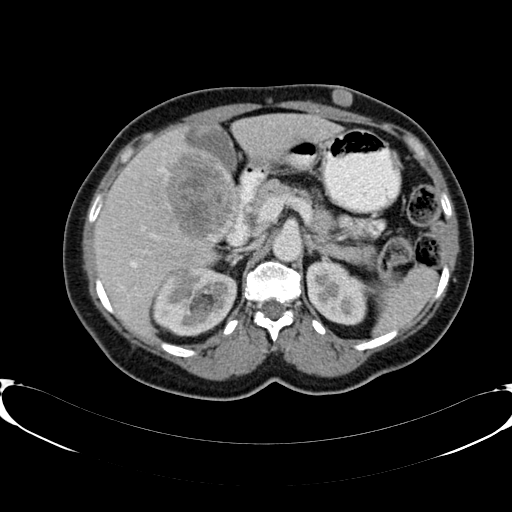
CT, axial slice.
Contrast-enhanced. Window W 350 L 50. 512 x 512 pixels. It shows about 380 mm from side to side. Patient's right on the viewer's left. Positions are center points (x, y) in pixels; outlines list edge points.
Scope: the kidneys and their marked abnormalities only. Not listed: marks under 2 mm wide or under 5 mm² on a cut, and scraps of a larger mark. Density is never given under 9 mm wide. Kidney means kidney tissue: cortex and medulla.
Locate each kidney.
Right kidney tissue: outline (191, 268) (202, 268) (218, 275) (228, 277) (233, 280) (236, 287) (236, 292) (230, 310) (226, 317) (217, 326) (198, 335) (184, 336) (176, 334) (158, 323) (154, 316) (154, 307) (163, 285) (178, 271) (179, 274) (177, 277) (176, 284) (184, 292) (188, 294) (192, 292) (198, 280) (198, 278) (187, 270). Left kidney tissue: outline (318, 261) (329, 261) (330, 263) (340, 264) (348, 271) (348, 273) (351, 276) (356, 278) (364, 287) (366, 298) (366, 313) (364, 319) (361, 322) (357, 323) (356, 325) (344, 325) (343, 323) (330, 321) (324, 315) (319, 313) (315, 309) (311, 301) (309, 301) (309, 295) (307, 291) (307, 269) (311, 264) (317, 263), at the level of its upper pole.
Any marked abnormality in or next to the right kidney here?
Yes. The right kidney has a focal abnormality of 18 x 17 mm, anterior part, outline (182, 270) (187, 270) (198, 277) (198, 281) (195, 285) (195, 288) (192, 293) (190, 294) (183, 292) (176, 285) (177, 276) (179, 272) (181, 272); about 70 HU inside, darker than the nearby kidney tissue (about 100 HU).
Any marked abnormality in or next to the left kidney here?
No. The left kidney shows no marked focal abnormality here.